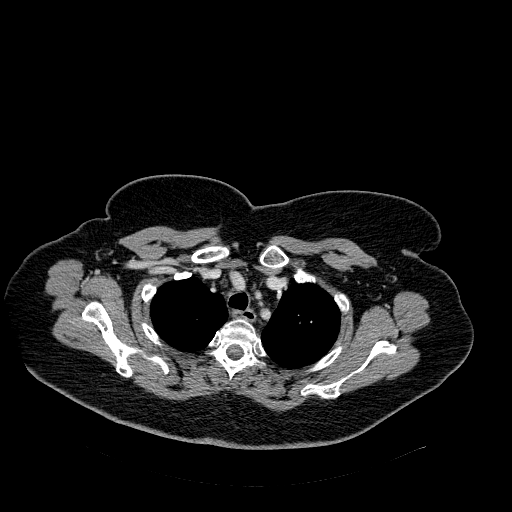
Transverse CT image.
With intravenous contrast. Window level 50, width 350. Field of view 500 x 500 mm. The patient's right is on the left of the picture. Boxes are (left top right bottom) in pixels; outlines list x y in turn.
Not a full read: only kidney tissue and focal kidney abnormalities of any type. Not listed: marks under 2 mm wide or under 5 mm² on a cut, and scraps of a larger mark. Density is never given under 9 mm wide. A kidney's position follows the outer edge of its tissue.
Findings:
This slice is roughly 22 cm above the level of the kidneys and shows no kidney.